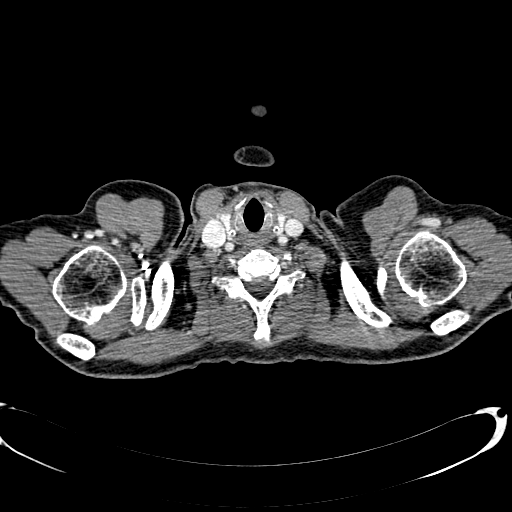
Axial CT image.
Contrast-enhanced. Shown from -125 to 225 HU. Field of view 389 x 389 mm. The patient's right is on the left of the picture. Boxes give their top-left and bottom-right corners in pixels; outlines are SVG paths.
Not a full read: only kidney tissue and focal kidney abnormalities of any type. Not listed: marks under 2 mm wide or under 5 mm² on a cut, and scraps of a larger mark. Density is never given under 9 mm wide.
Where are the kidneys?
The slice lies above the level of the kidney, by about 30 cm; no kidney tissue is cut.
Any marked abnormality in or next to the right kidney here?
No.
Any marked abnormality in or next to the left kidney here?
No.